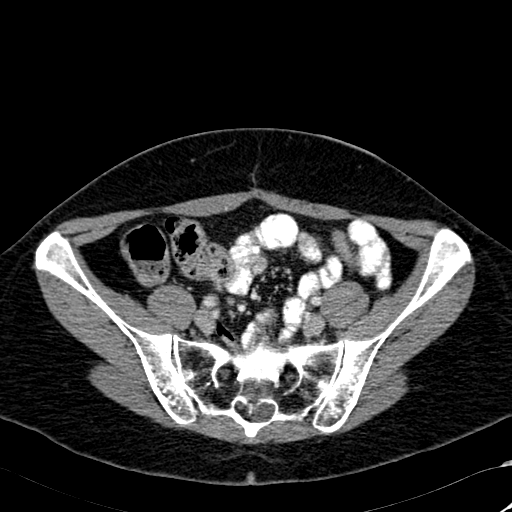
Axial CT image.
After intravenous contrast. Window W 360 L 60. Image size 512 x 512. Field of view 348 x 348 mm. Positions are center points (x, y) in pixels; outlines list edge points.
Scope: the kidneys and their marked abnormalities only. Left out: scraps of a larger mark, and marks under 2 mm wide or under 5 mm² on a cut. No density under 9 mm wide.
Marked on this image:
The slice lies below the level of the kidneys, by about 4 cm; no kidney tissue is cut.